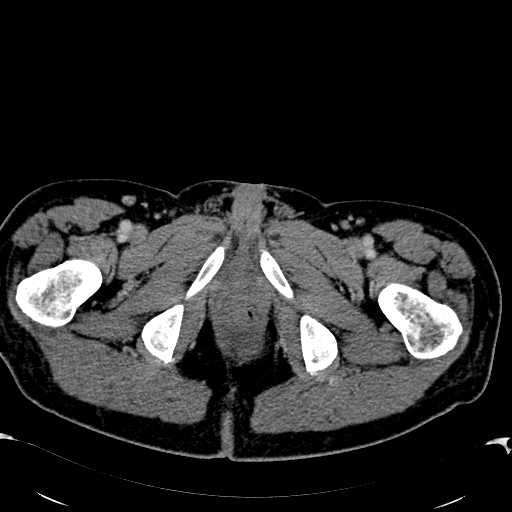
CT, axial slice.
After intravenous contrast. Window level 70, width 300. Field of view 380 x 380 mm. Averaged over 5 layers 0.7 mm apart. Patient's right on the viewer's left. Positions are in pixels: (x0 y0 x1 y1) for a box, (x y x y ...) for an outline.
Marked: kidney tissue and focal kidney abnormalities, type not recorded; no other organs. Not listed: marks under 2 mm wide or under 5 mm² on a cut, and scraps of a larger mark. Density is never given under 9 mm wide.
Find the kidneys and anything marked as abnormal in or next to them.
The slice lies below the level of the kidneys, by roughly 15 cm; no kidney tissue is cut.